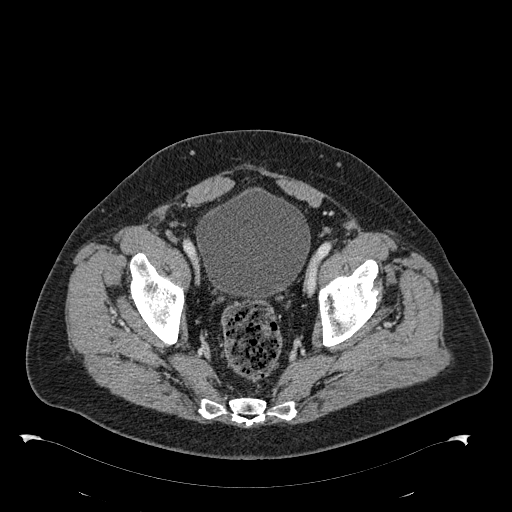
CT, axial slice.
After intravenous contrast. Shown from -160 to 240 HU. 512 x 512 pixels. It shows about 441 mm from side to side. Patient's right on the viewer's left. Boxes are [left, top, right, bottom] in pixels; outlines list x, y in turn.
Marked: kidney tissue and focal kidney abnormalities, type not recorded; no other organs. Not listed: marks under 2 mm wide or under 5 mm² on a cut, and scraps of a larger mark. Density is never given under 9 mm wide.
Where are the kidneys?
This slice is about 15 cm below the level of the kidneys and shows no kidney.
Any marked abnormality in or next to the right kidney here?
No.
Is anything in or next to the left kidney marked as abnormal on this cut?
No.